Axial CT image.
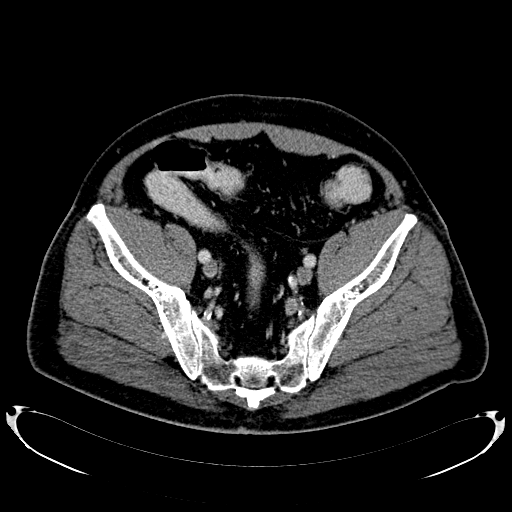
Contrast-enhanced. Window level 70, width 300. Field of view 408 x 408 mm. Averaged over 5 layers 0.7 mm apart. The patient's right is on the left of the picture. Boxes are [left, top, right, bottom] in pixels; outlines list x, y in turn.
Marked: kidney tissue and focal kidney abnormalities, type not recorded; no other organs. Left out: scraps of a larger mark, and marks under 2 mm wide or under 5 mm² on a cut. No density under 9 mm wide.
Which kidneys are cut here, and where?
No kidney is on this slice, which lies roughly 8 cm below the level of the kidneys.
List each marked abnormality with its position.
None.